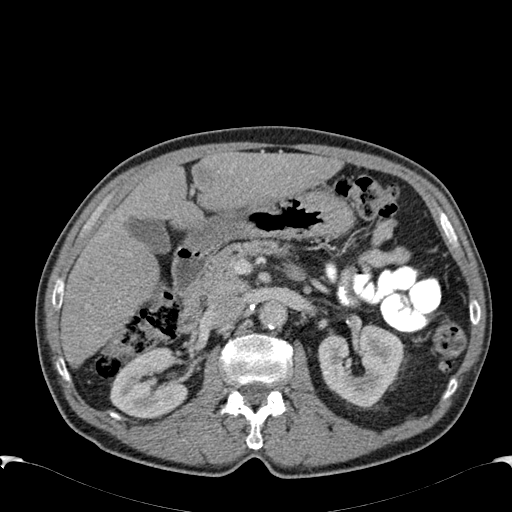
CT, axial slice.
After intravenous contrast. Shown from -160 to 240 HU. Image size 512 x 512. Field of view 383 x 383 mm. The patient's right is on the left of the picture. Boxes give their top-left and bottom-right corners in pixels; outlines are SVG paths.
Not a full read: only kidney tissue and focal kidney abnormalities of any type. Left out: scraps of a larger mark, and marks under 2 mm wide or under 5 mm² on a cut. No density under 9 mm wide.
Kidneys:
Right kidney tissue: outline M156 348H170L168 349L172 350L169 352L175 355L176 362L174 365L166 370H160L152 374L148 373L141 379L142 383L150 384L155 389L161 385L162 386L169 383H180L187 388V396L185 402L168 413L156 418L142 419L128 415L119 410L111 400L113 382L119 372L131 361Z, at the level of its middle third. Left kidney tissue: outline M368 326L379 327L398 337L401 341L403 349L400 367L390 386L385 391L379 401L369 406H361L343 398L332 390L326 383L322 374V367L319 361V348L325 338L341 337L346 339L348 344V352L346 354L344 362L345 371L348 376V375L356 379L361 378L366 374L367 372L363 366V355L360 349V339L362 335V329Z.
No focal abnormality is marked in either kidney on this image.